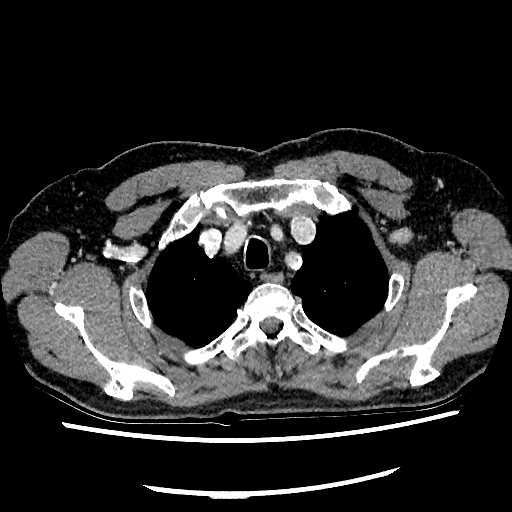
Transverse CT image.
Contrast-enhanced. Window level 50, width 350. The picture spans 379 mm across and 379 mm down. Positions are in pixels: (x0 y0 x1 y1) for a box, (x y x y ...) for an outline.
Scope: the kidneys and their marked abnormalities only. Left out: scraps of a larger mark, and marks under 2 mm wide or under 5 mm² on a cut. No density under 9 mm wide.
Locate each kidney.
This slice is about 25 cm above the level of the kidneys and shows no kidney.
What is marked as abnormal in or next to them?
None.